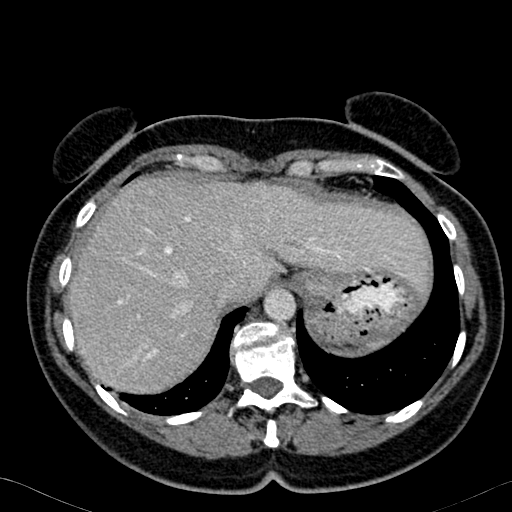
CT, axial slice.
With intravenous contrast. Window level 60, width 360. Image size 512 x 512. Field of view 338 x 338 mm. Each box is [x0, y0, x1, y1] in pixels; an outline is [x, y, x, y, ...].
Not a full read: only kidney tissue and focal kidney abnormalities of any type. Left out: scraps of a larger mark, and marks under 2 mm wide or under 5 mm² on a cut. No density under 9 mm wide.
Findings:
This slice is less than 3 cm above the level of the kidneys and shows no kidney.